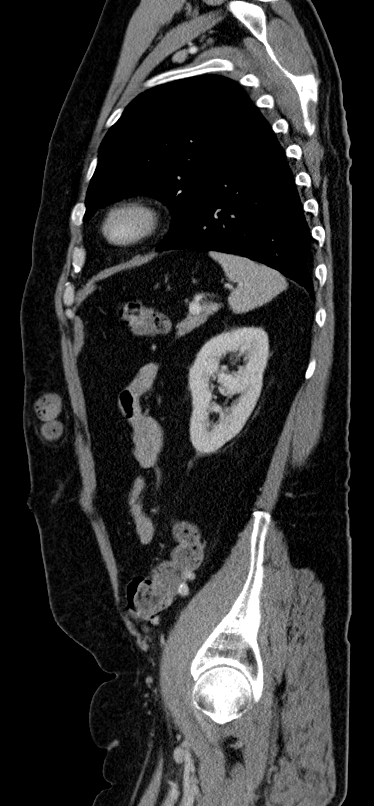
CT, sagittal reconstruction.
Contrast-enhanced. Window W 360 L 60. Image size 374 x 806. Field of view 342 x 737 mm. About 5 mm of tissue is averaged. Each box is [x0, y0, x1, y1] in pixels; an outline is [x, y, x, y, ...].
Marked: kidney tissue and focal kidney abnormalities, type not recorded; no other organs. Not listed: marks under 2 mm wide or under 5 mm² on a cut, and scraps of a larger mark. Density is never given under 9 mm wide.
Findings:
Left kidney tissue: outline [251, 327, 260, 328, 265, 331, 268, 335, 269, 340, 269, 355, 266, 368, 263, 372, 262, 388, 257, 406, 244, 427, 239, 431, 238, 434, 219, 448, 217, 451, 210, 455, 200, 454, 192, 446, 190, 439, 190, 417, 193, 402, 193, 398, 189, 387, 190, 370, 200, 348, 210, 339, 221, 333, 239, 328].
No focal lesion is recorded in the left kidney on this cut.